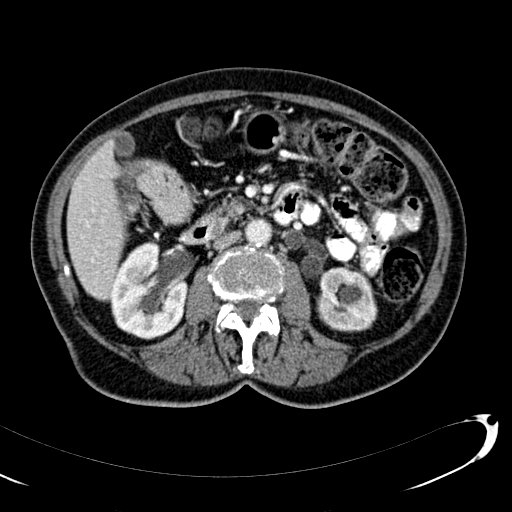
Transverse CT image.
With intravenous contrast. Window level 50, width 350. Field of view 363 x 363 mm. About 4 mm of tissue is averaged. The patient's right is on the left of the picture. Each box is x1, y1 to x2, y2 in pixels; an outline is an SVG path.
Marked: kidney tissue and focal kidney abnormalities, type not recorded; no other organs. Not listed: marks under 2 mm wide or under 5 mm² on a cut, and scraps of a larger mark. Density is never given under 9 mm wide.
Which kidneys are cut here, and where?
Right kidney tissue: outline M144 244L157 245L158 264L154 274L150 277L151 279L155 278L154 286L152 287L150 293L146 295L141 301L140 308L142 309V311L146 315H147L148 313L151 315H153L154 313L161 312L164 308L165 300L168 297V293L171 290L172 286L175 284V282H185L187 286V294L182 319L168 333L163 334L162 336L153 337L152 339H144L143 337L135 336L134 334L127 333L125 330L120 329L118 327L116 318L114 317L113 303L111 302L110 296L111 285L113 284L118 269L126 261L128 255L131 252Z. Left kidney tissue: outline M334 268H347L349 271L360 272L370 282L372 292L374 293L375 305L377 306V317L375 318L374 323L368 329L360 331H344L333 329L320 317L319 308L317 307L320 296L322 295V286L320 285V282L322 281L323 274H325L330 269Z, cut through its lower pole.
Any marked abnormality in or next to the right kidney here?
No. No abnormality is recorded in the right kidney on this cut.
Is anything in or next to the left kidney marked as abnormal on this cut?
No. The left kidney shows no marked abnormality here.